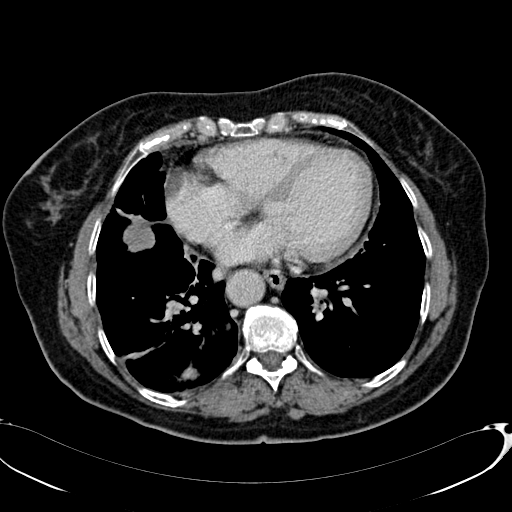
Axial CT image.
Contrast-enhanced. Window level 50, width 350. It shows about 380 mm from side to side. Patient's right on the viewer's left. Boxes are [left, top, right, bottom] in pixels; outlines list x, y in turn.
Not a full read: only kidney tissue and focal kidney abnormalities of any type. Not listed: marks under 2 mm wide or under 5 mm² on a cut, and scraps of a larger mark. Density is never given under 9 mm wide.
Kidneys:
This slice is about 9 cm above the level of the kidneys and shows no kidney.